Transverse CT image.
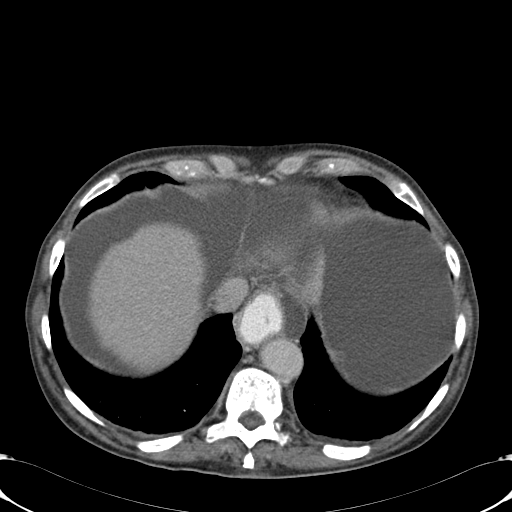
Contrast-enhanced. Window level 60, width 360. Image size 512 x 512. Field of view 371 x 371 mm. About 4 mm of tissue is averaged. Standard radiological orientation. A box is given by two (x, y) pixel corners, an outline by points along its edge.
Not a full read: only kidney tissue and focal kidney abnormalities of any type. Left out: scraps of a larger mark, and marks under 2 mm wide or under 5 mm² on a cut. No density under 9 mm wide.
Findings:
No kidney is on this slice, which lies about 9 cm above the level of the kidneys.